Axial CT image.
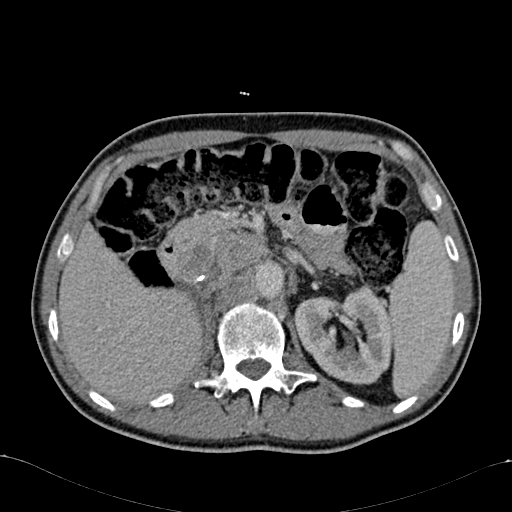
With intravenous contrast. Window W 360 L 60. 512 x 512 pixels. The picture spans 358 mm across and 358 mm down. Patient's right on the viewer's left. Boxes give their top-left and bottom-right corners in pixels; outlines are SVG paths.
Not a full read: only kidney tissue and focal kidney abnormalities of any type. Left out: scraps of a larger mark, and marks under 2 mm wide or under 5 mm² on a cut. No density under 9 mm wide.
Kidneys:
The right kidney is absent. Left kidney x1=293 y1=288 x2=394 y2=387.
No lesion is recorded in the left kidney on this cut.